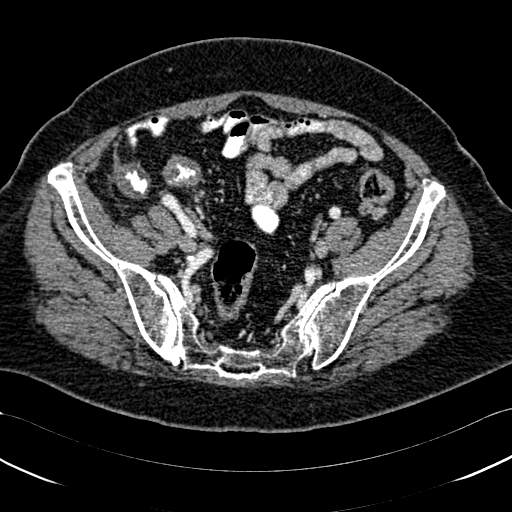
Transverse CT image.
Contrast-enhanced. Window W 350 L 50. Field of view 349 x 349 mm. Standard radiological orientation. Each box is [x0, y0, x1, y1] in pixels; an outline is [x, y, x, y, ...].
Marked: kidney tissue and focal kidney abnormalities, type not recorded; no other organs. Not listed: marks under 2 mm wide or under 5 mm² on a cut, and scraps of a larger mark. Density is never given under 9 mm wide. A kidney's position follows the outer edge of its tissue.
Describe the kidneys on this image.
No kidney is on this slice, which lies roughly 9 cm below the level of the kidneys.